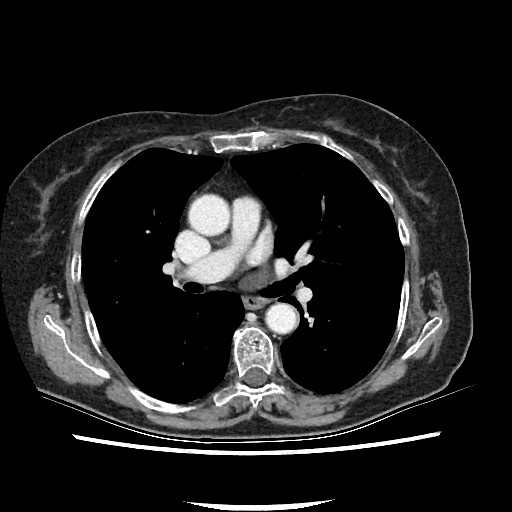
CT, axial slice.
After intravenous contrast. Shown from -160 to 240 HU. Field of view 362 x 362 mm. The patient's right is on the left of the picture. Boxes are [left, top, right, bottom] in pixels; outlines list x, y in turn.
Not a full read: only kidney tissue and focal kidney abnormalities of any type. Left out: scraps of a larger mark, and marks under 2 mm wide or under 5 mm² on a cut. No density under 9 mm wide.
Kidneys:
The slice lies above the level of the kidneys, by about 15 cm; no kidney tissue is cut.